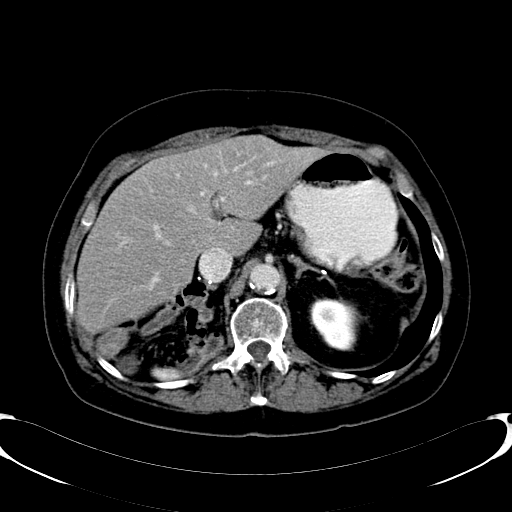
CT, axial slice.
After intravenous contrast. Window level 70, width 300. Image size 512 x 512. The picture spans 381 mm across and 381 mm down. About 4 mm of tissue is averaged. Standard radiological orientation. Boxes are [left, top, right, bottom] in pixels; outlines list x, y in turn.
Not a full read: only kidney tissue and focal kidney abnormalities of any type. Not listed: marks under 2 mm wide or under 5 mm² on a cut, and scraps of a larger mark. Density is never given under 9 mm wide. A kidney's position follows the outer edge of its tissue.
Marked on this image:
No right kidney on this image. The left renal parenchyma is at [310, 298, 357, 351], cut through its upper pole.
No focal abnormality is recorded in the left kidney on this cut.